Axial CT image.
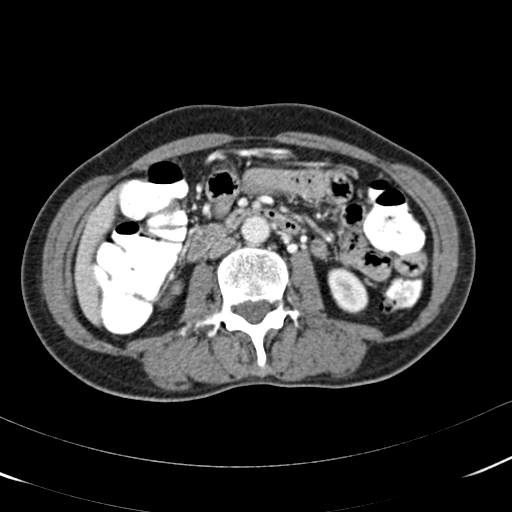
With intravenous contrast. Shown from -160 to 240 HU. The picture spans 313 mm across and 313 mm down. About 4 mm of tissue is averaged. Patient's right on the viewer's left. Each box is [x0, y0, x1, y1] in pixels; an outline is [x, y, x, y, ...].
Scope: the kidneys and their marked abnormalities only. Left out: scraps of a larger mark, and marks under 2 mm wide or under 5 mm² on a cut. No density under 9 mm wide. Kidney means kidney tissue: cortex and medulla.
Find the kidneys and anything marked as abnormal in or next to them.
The right kidney is barely touched by this cut. The left renal parenchyma is at [327, 268, 368, 314], at the level of its lower third.
The left kidney shows no marked lesion here.